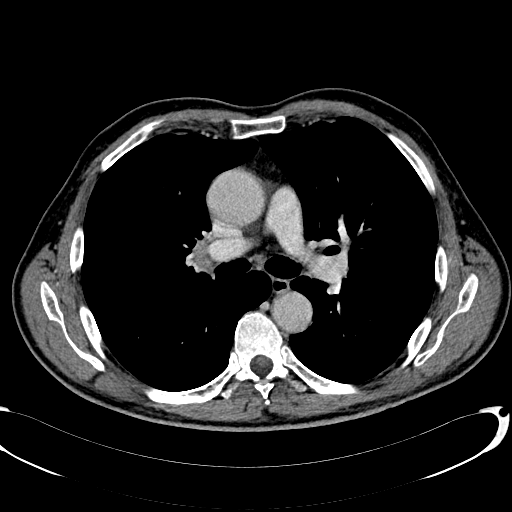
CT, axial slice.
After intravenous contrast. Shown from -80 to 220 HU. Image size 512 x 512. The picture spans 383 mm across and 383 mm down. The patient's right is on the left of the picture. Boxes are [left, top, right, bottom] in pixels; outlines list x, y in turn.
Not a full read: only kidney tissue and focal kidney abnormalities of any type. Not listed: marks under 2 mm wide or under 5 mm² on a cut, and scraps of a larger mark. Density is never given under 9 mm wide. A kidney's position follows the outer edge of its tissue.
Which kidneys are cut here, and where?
No kidney is on this slice, which lies roughly 18 cm above the level of the kidneys.
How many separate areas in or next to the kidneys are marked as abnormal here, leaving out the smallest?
None.